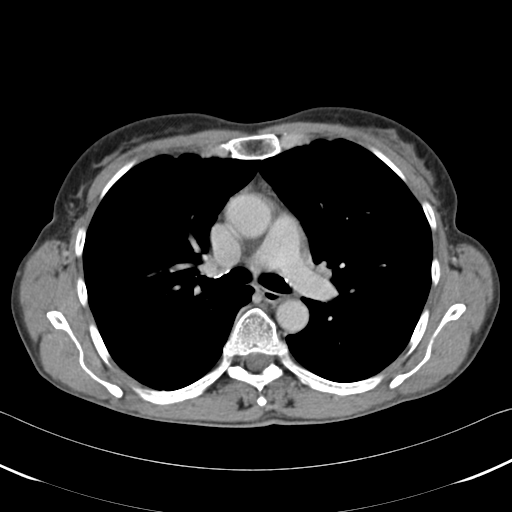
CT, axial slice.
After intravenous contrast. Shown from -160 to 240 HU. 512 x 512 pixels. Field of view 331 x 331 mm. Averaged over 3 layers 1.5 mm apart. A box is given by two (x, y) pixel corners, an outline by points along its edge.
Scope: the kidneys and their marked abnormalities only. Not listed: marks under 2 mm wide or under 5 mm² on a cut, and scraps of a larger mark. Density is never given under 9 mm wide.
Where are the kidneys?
This slice is roughly 15 cm above the level of the kidneys and shows no kidney.
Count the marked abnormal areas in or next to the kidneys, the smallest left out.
None.